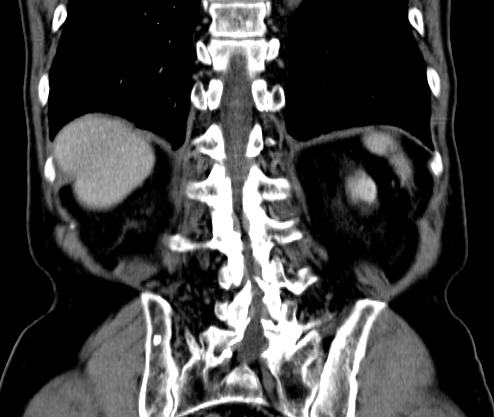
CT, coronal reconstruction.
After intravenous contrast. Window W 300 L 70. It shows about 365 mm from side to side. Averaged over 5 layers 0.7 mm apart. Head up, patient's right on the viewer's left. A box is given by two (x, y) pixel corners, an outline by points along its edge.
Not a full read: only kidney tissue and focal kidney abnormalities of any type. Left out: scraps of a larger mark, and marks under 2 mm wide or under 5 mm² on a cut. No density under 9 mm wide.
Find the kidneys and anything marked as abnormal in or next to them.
The right kidney is not seen on this cut. Left kidney tissue: (346, 170)-(379, 205).
The left kidney shows no marked focal abnormality here.